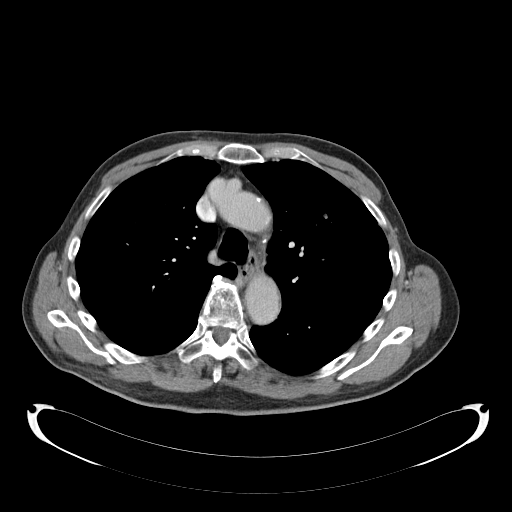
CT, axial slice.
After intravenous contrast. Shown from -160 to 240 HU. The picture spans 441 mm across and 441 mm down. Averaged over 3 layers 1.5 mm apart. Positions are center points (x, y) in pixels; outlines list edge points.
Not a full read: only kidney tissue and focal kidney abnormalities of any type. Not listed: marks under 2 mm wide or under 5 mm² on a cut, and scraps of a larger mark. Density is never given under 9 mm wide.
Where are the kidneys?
No kidney is on this slice, which lies roughly 17 cm above the level of the kidneys.
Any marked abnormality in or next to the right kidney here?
No.
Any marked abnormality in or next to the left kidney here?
No.